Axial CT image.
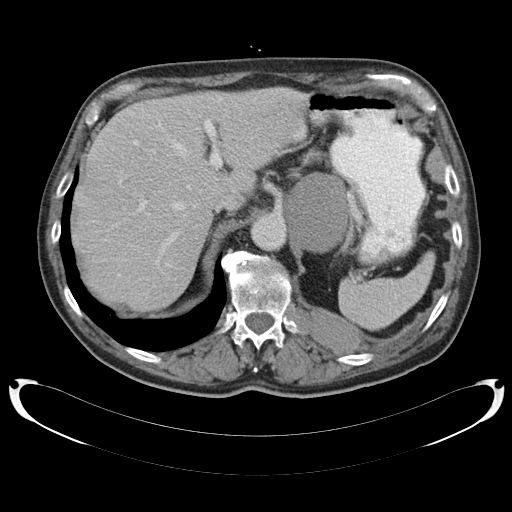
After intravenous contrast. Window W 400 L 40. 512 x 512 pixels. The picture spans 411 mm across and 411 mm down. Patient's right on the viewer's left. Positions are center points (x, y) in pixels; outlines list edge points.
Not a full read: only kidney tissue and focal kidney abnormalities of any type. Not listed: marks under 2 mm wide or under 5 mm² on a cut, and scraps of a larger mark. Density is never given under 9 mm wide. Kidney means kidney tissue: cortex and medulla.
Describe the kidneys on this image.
This slice is less than 3 cm above the level of the kidneys and shows no kidney.